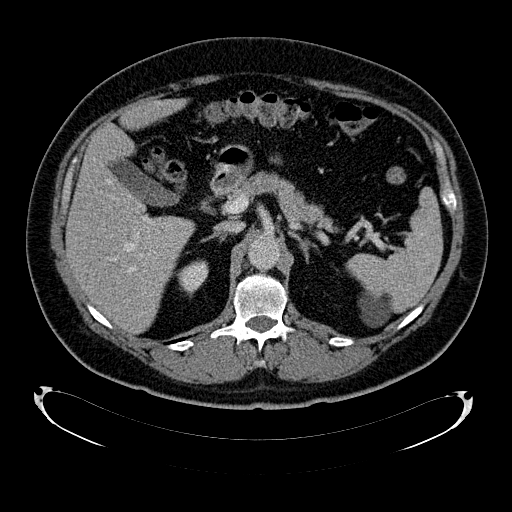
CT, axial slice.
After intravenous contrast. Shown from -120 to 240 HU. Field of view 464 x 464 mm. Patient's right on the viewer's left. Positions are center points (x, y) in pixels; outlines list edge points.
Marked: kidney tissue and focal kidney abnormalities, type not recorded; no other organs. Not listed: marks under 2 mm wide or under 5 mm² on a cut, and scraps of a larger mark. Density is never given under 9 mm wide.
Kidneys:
Right kidney tissue: outline (197, 262) (205, 262) (208, 267) (208, 273) (205, 281) (197, 291) (192, 290) (188, 291) (184, 289) (179, 281) (180, 271) (190, 264), at the level of its upper third. On the left, this cut meets only the focal lesion; it joins the kidney tissue on other slices.
[{"finding": "focal lesion", "kidney": "left", "size": "36 x 32 mm", "density": "average density 0 HU, close to water in density", "location": "center (375, 308)"}]
The right kidney shows no marked focal lesion here.